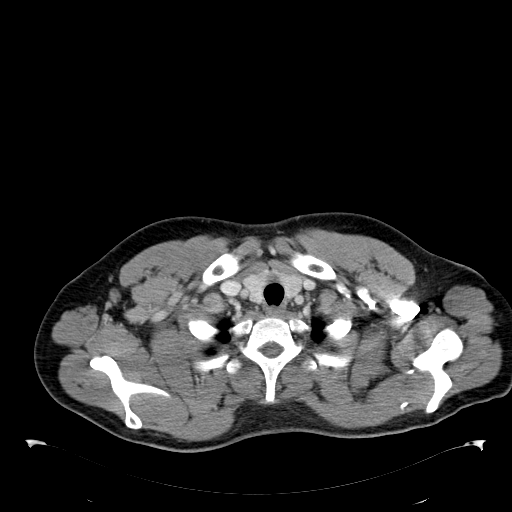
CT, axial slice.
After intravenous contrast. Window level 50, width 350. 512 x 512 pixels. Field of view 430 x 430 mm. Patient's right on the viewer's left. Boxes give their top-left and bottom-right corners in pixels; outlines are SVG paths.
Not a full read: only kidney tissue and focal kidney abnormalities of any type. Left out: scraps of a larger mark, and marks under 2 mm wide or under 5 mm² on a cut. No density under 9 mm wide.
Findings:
No kidney is on this slice, which lies about 26 cm above the level of the kidneys.